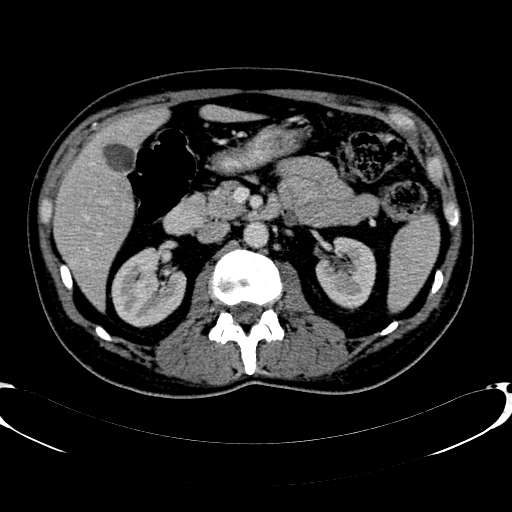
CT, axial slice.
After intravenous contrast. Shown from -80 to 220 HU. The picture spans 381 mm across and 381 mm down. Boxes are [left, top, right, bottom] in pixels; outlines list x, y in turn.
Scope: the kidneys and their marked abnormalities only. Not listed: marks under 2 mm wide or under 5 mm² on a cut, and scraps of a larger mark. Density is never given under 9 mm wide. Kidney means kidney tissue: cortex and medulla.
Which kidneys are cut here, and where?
Right kidney tissue: outline [149, 247, 153, 247, 157, 250, 161, 250, 159, 269, 156, 272, 156, 293, 157, 294, 160, 291, 163, 287, 163, 282, 166, 281, 173, 273, 181, 273, 184, 275, 186, 278, 186, 288, 180, 304, 167, 317, 160, 321, 159, 323, 138, 327, 137, 325, 129, 324, 118, 314, 112, 297, 112, 284, 118, 270, 121, 268, 122, 265, 125, 262, 127, 262, 130, 258, 132, 258, 134, 255, 140, 253, 145, 249, 148, 249]; the slice crosses its mid portion. Left kidney tissue: outline [337, 238, 353, 239, 354, 241, 363, 243, 372, 251, 375, 257, 376, 275, 374, 288, 372, 289, 368, 300, 363, 305, 358, 306, 357, 308, 345, 308, 344, 306, 336, 304, 324, 292, 324, 290, 321, 288, 320, 283, 317, 280, 316, 266, 321, 259, 327, 259, 335, 267, 336, 270, 341, 271, 342, 273, 346, 273, 349, 266, 351, 265, 351, 262, 349, 261, 349, 259, 345, 257, 340, 250, 333, 246, 333, 242].
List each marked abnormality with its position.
No focal abnormality is marked in either kidney on this image.